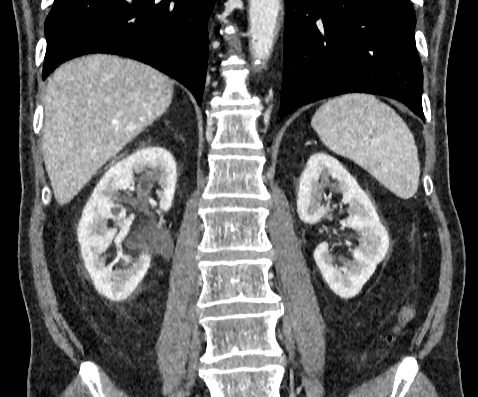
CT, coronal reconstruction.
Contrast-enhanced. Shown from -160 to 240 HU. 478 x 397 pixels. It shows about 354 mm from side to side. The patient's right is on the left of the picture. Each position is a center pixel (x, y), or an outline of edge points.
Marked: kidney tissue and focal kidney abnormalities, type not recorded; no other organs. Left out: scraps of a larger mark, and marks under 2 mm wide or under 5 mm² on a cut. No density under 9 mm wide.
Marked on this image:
Right kidney tissue: outline (145, 147) (164, 147) (175, 158) (177, 166) (176, 191) (172, 198) (172, 203) (169, 209) (163, 210) (161, 208) (160, 198) (161, 187) (157, 182) (150, 179) (144, 171) (136, 172) (134, 175) (134, 185) (127, 190) (122, 191) (119, 194) (117, 201) (120, 207) (112, 208) (110, 210) (114, 216) (118, 216) (122, 208) (125, 208) (126, 212) (119, 224) (112, 218) (107, 221) (107, 227) (109, 229) (114, 229) (115, 235) (112, 238) (110, 245) (102, 254) (102, 256) (106, 264) (112, 264) (113, 268) (124, 268) (133, 262) (137, 261) (142, 255) (149, 256) (148, 271) (133, 295) (125, 301) (115, 302) (104, 296) (93, 283) (91, 276) (81, 257) (81, 247) (77, 236) (77, 228) (79, 226) (80, 220) (83, 216) (83, 212) (89, 198) (92, 195) (92, 192) (106, 172) (120, 160) (136, 152) (137, 150). Left kidney tissue: outline (317, 152) (322, 152) (333, 156) (354, 177) (357, 184) (370, 198) (370, 200) (376, 208) (376, 211) (384, 227) (387, 230) (389, 237) (387, 255) (377, 265) (372, 276) (362, 287) (360, 292) (351, 299) (342, 299) (330, 289) (323, 279) (323, 276) (316, 265) (314, 256) (315, 248) (321, 242) (326, 242) (329, 246) (331, 254) (334, 257) (335, 265) (340, 268) (343, 266) (344, 263) (348, 263) (352, 260) (352, 250) (360, 243) (357, 233) (346, 225) (346, 218) (348, 214) (347, 209) (349, 206) (343, 203) (342, 195) (337, 190) (337, 182) (331, 177) (329, 179) (329, 182) (322, 189) (324, 194) (323, 203) (329, 208) (329, 214) (326, 217) (322, 218) (314, 225) (308, 225) (300, 218) (299, 213) (297, 211) (298, 184) (306, 168) (308, 159) (311, 157) (311, 155).
[{"finding": "focal lesion", "kidney": "right", "site": "mid portion", "size": "8 x 7 mm", "location": "center (116, 211)"}]
The left kidney shows no marked focal lesion here.